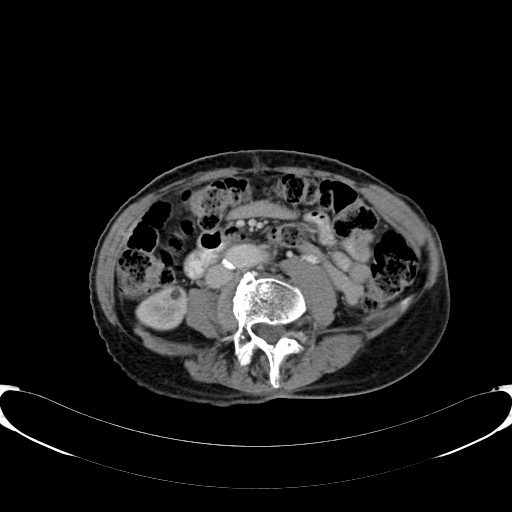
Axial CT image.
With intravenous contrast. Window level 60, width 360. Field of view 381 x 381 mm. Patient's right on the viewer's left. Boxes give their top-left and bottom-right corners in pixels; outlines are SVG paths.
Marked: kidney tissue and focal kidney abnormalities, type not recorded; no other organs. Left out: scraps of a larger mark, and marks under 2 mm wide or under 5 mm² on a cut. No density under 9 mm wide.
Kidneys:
Right kidney tissue: outline M171 287H176L170 296L173 300H177L181 296L179 288H182L185 291L188 297L187 314L181 325L172 330L158 331L142 324L135 316V308L137 305L150 295Z, cut through its lower pole. The left kidney is not seen on this cut.
The right kidney has an abnormality of 9 x 8 mm, anteromedial part, at x1=169 y1=287 x2=182 y2=301.